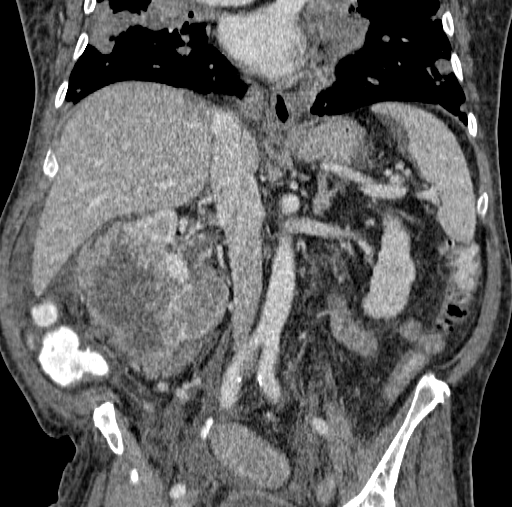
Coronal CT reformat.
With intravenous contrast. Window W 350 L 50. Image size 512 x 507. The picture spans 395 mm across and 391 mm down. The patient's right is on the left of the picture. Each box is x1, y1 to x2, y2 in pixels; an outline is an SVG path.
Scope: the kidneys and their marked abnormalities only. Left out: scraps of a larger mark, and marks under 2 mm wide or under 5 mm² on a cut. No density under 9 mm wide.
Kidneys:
Right kidney tissue: outline M162 208H172L178 216L176 221L175 237L166 245H161L150 234L154 232L151 228L147 226H139L137 224H127L128 221H140L145 216L153 214Z. Left kidney tissue: outline M386 212L399 216L410 236L411 257L415 265L416 278L411 287L410 297L408 299L407 305L402 313H400L392 319H373L371 317H368L364 313L363 298L369 291L373 267L377 261L378 253L381 248V237L382 232L384 230L382 227V216Z.
[{"finding": "focal lesion", "kidney": "right", "size": "126 by 114 mm", "density": "about 50 HU inside, hypodense to the adjacent parenchyma (85 HU)", "location": "outline M116 222L139 224L142 226H148L152 228L154 233L151 235L155 239L159 241L162 245H165L166 249L176 255L181 262L189 263L188 269L190 274H195L197 270H200L202 268H209L214 272L217 278L221 279L222 284L227 290L228 297L225 302V315L221 322V325L219 327H215L205 337L212 339L209 342L212 346L208 350H201L198 357L186 369L179 373H172L169 377H151L149 375H145L147 371L141 367H130L136 365L126 363L127 361L124 356L115 354V346L113 344H106L108 339L105 336H91L89 334H85L84 331L90 327V318L87 310L84 307L85 303L83 300L85 299L82 297L85 294V293L77 291L79 285L73 278V263L77 261L80 251L86 247L85 243L88 241H94L99 233L102 231H106Z"}]
No focal lesion is recorded in the left kidney on this cut.